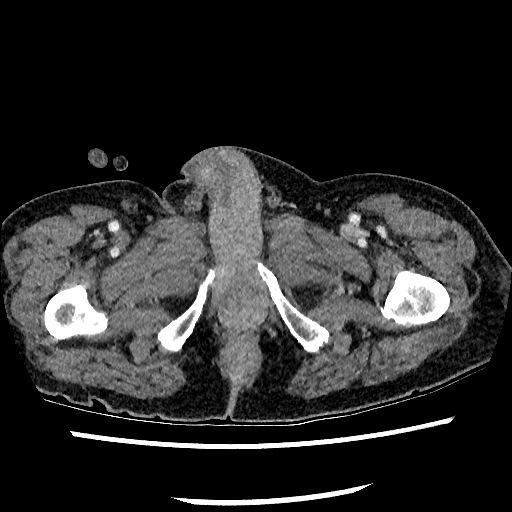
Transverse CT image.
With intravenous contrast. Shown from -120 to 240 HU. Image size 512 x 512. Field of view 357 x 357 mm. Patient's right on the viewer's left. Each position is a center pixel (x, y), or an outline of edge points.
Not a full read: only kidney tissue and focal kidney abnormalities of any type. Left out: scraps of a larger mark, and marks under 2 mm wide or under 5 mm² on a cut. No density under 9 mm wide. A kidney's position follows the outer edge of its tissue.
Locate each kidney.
This slice is roughly 17 cm below the level of the kidneys and shows no kidney.
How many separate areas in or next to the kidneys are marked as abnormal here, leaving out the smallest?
None.